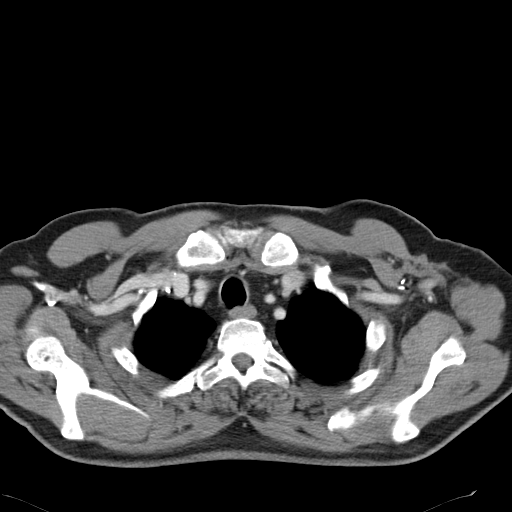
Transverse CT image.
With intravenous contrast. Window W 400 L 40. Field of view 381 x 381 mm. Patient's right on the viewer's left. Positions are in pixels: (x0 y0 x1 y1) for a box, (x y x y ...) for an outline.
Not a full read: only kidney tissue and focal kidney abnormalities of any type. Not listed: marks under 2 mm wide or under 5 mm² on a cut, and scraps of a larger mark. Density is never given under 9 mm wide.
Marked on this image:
This slice is about 23 cm above the level of the kidneys and shows no kidney.